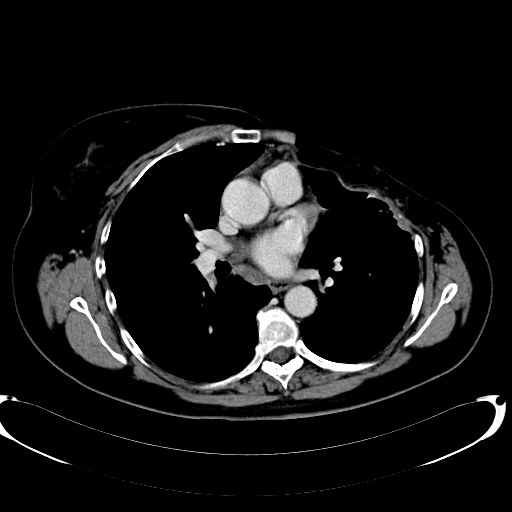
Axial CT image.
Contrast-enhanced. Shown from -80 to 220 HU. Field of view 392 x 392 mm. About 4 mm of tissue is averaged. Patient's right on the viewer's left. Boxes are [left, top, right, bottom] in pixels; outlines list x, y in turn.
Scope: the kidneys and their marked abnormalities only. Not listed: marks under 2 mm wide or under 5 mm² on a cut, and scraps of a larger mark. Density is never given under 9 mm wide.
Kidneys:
No kidney is on this slice, which lies roughly 14 cm above the level of the kidneys.